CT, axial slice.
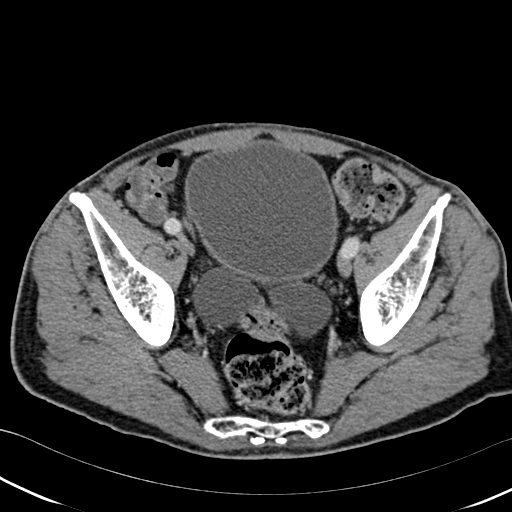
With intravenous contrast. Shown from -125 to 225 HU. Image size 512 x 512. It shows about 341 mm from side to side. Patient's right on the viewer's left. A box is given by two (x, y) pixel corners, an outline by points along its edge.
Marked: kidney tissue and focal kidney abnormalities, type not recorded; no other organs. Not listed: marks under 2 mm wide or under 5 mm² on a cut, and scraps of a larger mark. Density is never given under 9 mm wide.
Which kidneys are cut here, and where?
No kidney is on this slice, which lies about 13 cm below the level of the kidneys.
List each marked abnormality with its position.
None.